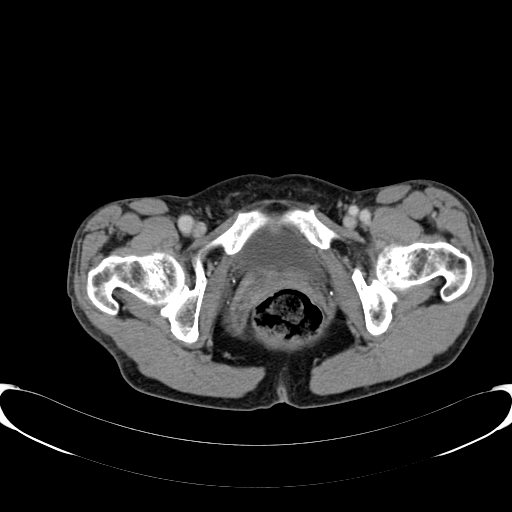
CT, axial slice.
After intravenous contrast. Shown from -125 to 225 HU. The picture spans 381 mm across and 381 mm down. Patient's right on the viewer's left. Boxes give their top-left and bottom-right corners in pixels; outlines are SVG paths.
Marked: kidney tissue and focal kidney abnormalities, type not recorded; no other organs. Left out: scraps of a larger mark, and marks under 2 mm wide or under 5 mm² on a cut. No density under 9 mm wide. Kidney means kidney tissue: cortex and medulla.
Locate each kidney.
The slice lies below the level of the kidneys, by about 15 cm; no kidney tissue is cut.
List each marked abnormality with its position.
None.